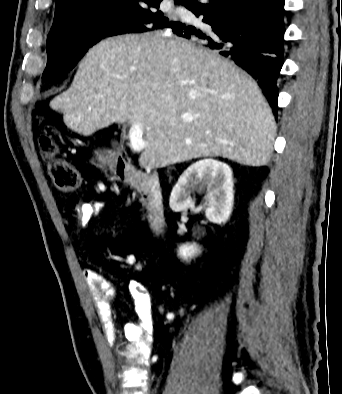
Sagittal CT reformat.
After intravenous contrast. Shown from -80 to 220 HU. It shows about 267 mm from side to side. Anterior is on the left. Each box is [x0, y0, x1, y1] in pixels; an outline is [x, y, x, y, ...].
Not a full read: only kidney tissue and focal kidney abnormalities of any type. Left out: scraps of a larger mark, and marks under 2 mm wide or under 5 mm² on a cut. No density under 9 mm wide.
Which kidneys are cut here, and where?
Right kidney tissue: in two parts, outline [208, 158, 217, 159, 228, 164, 231, 166, 233, 171, 233, 182, 235, 192, 233, 197, 232, 212, 231, 216, 227, 218, 227, 222, 224, 224, 215, 224, 208, 220, 206, 217, 204, 192, 196, 193, 193, 196, 194, 206, 190, 210, 176, 212, 172, 211, 169, 206, 170, 194, 175, 183, 180, 178, 182, 172, 196, 161] and outline [188, 243, 197, 245, 200, 248, 200, 252, 199, 254, 192, 258, 183, 259, 179, 254, 179, 247].
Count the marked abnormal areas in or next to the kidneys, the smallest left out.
None.
The right kidney shows no marked focal abnormality here.